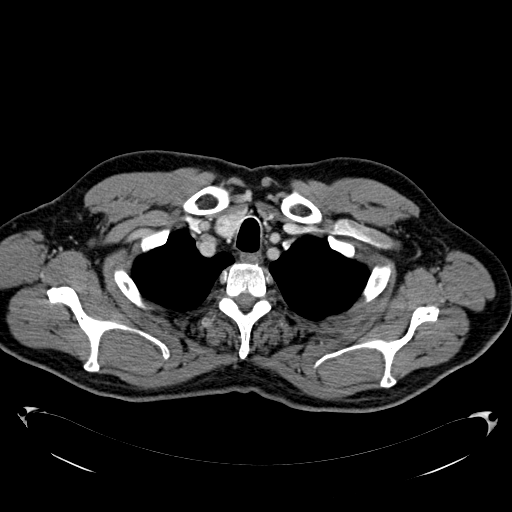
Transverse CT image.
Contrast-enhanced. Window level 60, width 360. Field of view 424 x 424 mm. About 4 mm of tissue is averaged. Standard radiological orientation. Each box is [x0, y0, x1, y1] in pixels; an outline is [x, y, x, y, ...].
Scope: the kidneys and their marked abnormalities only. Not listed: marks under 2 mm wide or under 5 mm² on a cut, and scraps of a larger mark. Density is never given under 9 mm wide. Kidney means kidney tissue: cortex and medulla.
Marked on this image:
This slice is roughly 25 cm above the level of the kidney and shows no kidney.